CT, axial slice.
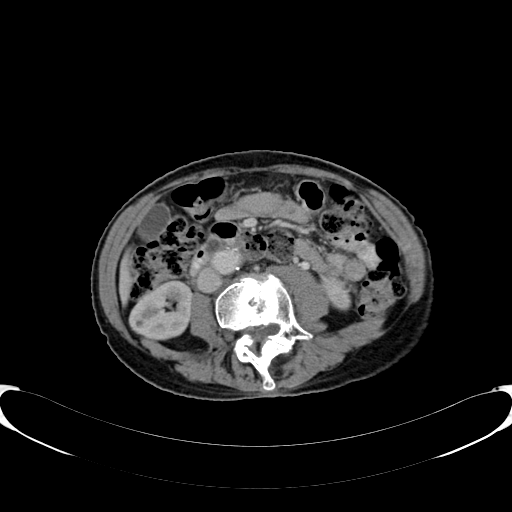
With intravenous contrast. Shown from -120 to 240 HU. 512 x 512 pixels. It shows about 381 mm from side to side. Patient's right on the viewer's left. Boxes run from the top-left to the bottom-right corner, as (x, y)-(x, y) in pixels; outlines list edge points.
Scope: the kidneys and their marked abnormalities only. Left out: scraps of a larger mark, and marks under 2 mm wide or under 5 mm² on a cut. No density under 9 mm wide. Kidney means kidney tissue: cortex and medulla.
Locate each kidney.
Right kidney tissue: outline (170, 281) (181, 281) (186, 284) (191, 291) (191, 318) (185, 331) (174, 338) (162, 341) (150, 339) (135, 333) (130, 326) (130, 314) (135, 304) (148, 292). Left kidney tissue: outline (324, 277) (331, 277) (340, 282) (343, 285) (345, 290) (350, 294) (351, 304) (348, 309) (341, 311) (334, 307) (329, 301) (326, 293) (321, 289) (321, 280); the slice crosses its lower pole.
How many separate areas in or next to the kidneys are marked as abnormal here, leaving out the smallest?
One.
- Focal lesion of the right kidney, lateral part, 5 x 4 mm, at (135, 319)-(144, 327).
No focal lesion is recorded in the left kidney on this cut.